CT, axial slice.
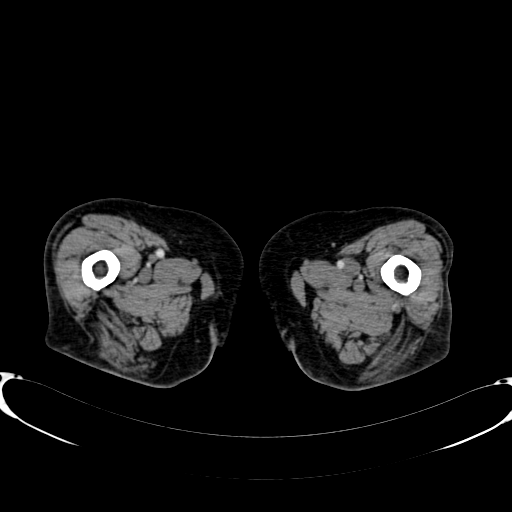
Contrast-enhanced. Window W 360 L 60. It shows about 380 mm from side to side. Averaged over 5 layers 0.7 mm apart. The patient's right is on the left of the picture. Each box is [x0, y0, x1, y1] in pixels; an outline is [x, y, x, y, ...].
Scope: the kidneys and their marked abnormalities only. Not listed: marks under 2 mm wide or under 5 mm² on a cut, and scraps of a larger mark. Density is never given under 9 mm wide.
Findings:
No kidney is on this slice, which lies about 24 cm below the level of the kidney.